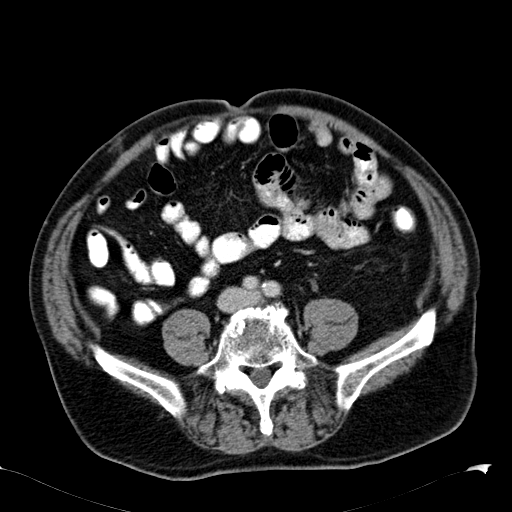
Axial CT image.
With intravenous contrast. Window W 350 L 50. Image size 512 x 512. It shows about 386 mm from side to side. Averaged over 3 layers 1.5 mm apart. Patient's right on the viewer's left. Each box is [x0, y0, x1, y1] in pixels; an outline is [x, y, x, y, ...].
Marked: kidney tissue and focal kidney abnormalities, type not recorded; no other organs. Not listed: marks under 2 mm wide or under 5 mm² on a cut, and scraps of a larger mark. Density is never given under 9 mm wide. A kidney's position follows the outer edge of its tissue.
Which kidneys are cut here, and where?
This slice is less than 3 cm below the level of the kidney and shows no kidney.
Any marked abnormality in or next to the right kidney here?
No.
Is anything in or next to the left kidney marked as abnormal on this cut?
No.